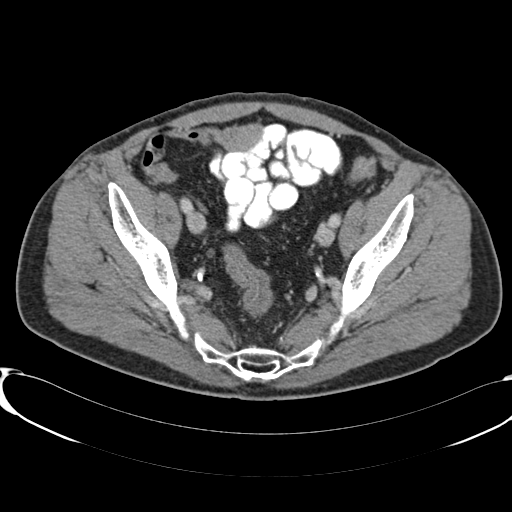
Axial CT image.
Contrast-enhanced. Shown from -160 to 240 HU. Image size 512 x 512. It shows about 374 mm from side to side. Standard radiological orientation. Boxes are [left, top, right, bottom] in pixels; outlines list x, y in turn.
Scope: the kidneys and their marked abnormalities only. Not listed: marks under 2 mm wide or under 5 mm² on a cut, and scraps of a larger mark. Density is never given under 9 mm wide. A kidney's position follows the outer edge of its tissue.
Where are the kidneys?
No kidney is on this slice, which lies about 13 cm below the level of the kidneys.
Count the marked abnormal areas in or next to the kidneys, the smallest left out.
None.